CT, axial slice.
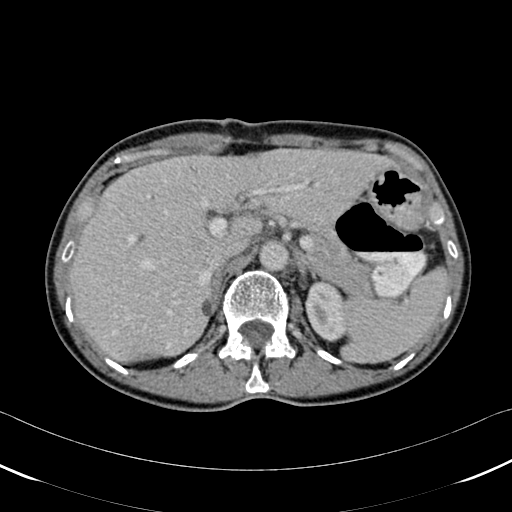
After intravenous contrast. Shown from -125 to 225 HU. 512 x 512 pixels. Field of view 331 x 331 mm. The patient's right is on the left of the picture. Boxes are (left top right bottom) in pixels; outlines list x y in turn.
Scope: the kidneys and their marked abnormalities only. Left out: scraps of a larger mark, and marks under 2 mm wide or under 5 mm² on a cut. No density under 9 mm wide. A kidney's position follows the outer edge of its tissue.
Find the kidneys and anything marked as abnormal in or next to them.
No right kidney on this image. Left kidney (304 281 348 342), at the level of its upper pole.
No focal lesion is recorded in the left kidney on this cut.